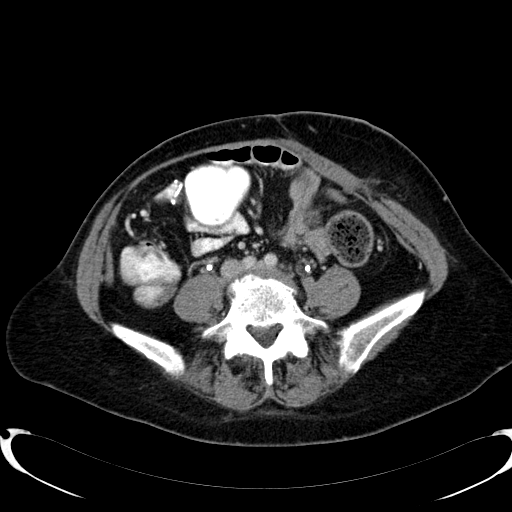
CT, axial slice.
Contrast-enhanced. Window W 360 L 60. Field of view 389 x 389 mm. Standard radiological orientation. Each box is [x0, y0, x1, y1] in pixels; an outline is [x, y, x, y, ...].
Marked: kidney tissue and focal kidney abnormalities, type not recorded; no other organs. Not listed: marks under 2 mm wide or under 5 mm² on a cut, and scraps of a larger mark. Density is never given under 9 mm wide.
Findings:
No kidney is on this slice, which lies about 5 cm below the level of the kidneys.